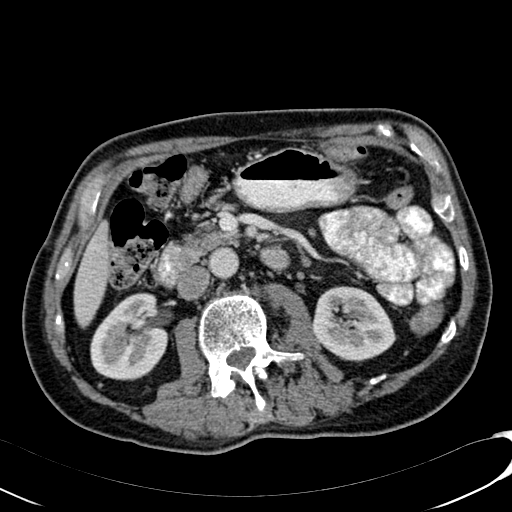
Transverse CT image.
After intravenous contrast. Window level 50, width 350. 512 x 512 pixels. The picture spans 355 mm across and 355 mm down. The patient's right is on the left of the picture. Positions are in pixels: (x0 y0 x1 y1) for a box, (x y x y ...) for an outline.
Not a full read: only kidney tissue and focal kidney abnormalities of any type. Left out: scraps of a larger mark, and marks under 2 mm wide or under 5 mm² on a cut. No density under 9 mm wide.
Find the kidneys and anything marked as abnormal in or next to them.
Right kidney tissue: (89 293 168 381), cut through its middle third. Left kidney tissue: (311 286 396 362).
No focal abnormality is marked in either kidney on this image.